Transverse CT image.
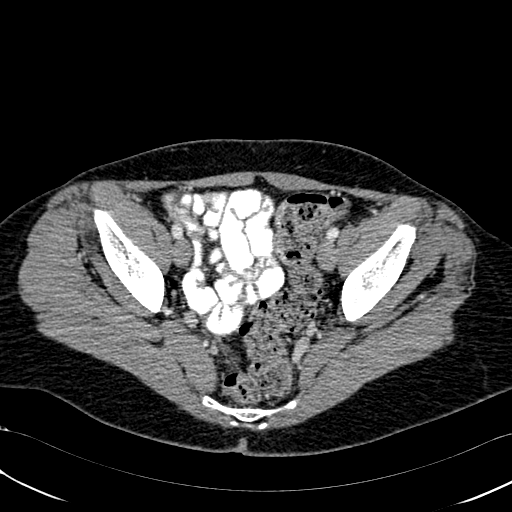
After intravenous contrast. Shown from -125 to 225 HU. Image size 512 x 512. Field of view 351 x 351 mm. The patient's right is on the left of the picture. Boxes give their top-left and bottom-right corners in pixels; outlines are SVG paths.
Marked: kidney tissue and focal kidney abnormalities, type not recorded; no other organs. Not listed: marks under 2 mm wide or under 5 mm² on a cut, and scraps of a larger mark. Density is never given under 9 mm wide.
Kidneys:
No kidney is on this slice, which lies about 13 cm below the level of the kidneys.